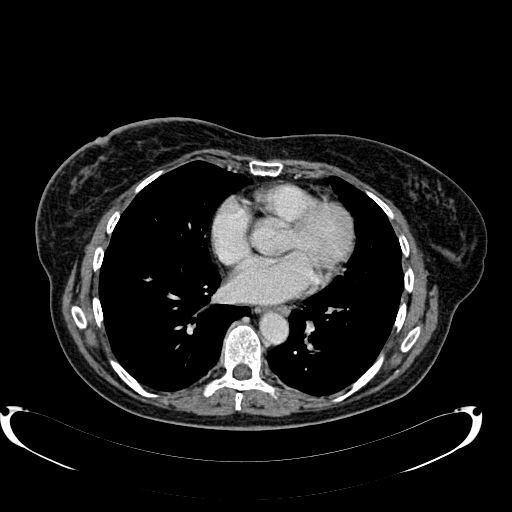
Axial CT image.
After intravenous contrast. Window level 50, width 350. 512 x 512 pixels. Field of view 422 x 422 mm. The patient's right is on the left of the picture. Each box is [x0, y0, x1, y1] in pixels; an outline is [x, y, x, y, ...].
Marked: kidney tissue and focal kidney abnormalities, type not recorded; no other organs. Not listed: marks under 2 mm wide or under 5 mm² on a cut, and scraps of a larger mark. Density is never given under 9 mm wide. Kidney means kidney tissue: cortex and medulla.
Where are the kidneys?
This slice is about 9 cm above the level of the kidneys and shows no kidney.
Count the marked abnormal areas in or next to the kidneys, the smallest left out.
None.